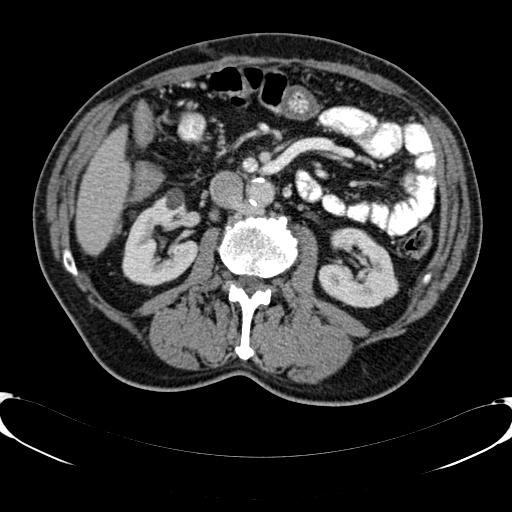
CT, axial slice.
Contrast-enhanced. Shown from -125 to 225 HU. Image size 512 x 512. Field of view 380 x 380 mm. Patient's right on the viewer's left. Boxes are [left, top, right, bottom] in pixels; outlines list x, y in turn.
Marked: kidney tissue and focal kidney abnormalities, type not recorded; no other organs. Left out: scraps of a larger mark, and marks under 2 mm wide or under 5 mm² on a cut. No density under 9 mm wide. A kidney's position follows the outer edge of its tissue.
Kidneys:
Right kidney tissue: outline [165, 196, 166, 206, 170, 210, 175, 210, 184, 205, 186, 208, 183, 211, 176, 214, 170, 220, 166, 227, 158, 225, 154, 229, 153, 237, 156, 244, 156, 251, 152, 258, 158, 263, 162, 262, 170, 255, 170, 250, 173, 245, 188, 241, 194, 241, 197, 243, 198, 253, 197, 257, 192, 262, 191, 265, 174, 280, 160, 285, 147, 286, 144, 284, 136, 283, 125, 276, 123, 272, 124, 250, 131, 229, 135, 224, 138, 216, 142, 212, 148, 210, 156, 201, 158, 201]; the slice crosses its middle third. The left renal parenchyma is at [317, 227, 401, 309], at the level of its middle third.
Right renal abnormality, at [132, 213, 138, 218]; only its edge is cut here. Abnormality of the right kidney, anterior part, 17 x 15 mm, outline [173, 188, 180, 189, 184, 193, 184, 205, 176, 210, 169, 210, 166, 207, 166, 193, 170, 189]; attenuation near 10 HU, near water density.
No abnormality is recorded in the left kidney on this cut.
Summary: two marked abnormalities.